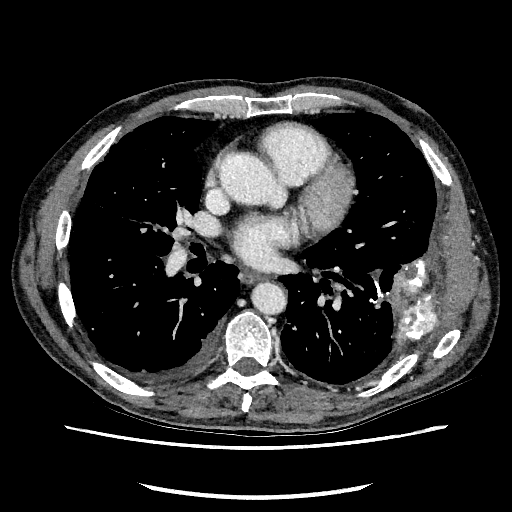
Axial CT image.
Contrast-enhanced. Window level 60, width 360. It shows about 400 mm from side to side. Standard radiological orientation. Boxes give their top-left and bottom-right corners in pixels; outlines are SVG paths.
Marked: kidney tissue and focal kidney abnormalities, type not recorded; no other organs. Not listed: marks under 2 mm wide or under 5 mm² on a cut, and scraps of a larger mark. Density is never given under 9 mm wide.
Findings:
No kidney is on this slice, which lies roughly 10 cm above the level of the kidneys.